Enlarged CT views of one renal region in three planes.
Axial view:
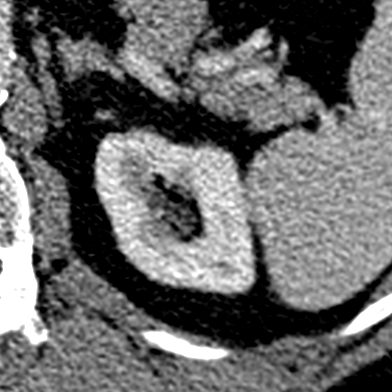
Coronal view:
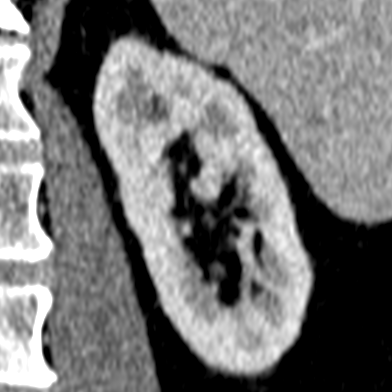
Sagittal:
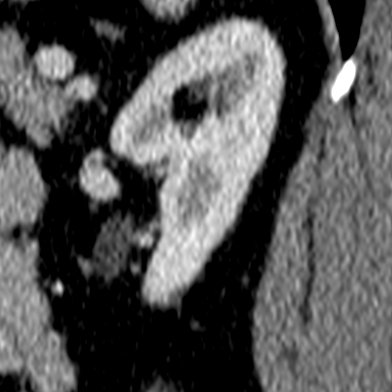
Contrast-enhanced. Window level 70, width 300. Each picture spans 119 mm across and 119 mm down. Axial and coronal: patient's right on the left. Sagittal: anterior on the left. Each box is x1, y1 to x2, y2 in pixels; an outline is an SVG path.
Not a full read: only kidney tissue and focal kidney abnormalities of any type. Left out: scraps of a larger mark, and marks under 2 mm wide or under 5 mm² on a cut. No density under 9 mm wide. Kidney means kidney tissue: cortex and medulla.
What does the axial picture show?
Left kidney tissue: x1=90 y1=132 x2=258 y2=299, at the level of its upper third.
No lesion is recorded in the left kidney on this cut.
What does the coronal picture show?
Left kidney x1=90 y1=35 x2=312 y2=378.
No focal abnormality is marked in the left kidney on this image.
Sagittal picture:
Left kidney tissue: x1=110 y1=12 x2=286 y2=305.
No lesion is recorded in the left kidney on this cut.